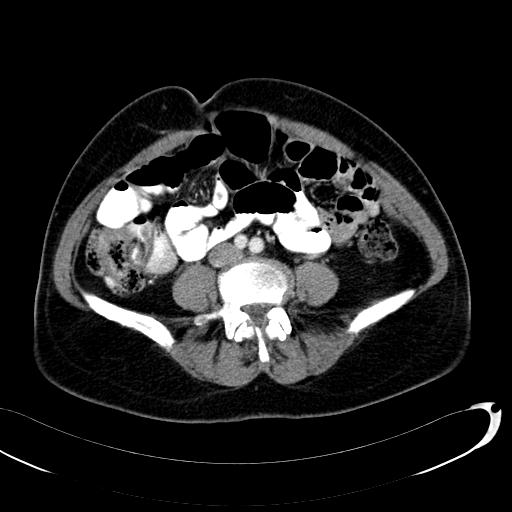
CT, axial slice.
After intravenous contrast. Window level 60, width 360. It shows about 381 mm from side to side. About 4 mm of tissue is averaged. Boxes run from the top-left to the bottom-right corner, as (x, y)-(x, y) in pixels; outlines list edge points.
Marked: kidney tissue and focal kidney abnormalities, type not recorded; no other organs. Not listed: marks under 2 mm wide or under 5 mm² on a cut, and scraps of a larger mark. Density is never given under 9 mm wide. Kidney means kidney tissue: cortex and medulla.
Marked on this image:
No kidney is on this slice, which lies less than 3 cm below the level of the kidneys.